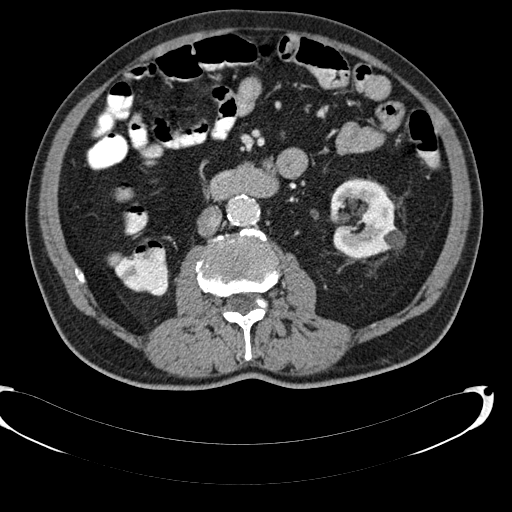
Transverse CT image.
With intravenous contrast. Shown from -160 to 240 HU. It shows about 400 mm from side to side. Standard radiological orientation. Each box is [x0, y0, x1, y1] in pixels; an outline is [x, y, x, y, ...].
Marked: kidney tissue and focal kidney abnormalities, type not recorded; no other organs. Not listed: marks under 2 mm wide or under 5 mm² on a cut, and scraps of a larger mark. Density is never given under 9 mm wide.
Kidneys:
The right renal fossa holds no kidney. Left kidney tissue: outline [351, 180, 365, 180, 379, 185, 386, 192, 389, 199, 392, 202, 395, 229, 386, 233, 383, 236, 383, 238, 393, 250, 388, 249, 375, 256, 367, 258, 352, 258, 340, 252, 336, 248, 334, 243, 334, 236, 338, 226, 344, 227, 356, 234, 358, 234, 366, 227, 366, 223, 363, 220, 363, 215, 367, 209, 367, 207, 366, 204, 360, 199, 357, 201, 345, 202, 341, 209, 337, 212, 336, 216, 331, 208, 333, 195, 336, 190, 341, 185].
The left kidney has a focal abnormality of 19 x 15 mm, posterolateral part, at [382, 228, 408, 250]; mean about 0 HU, close to water in density, lower than the kidney tissue beside it (about 160 HU).